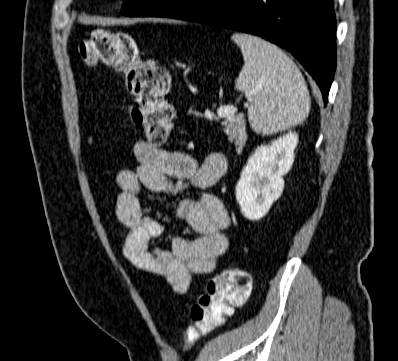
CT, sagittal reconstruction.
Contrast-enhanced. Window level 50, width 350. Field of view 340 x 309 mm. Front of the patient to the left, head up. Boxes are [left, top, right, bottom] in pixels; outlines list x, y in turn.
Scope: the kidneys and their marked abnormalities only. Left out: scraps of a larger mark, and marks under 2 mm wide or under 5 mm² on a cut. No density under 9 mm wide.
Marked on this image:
Left kidney tissue: [234, 133, 299, 221].